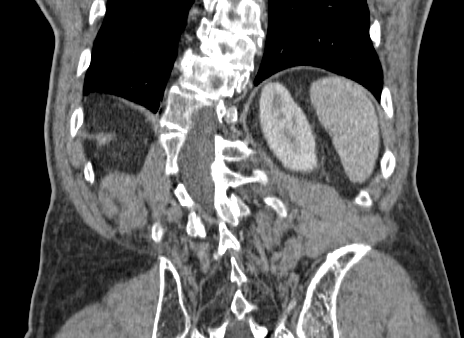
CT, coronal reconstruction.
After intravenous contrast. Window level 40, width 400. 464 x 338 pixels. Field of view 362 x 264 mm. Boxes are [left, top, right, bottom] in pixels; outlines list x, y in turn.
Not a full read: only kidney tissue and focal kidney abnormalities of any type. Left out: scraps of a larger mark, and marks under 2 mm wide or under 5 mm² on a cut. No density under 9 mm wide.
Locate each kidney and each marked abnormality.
The right kidney is not seen on this cut. Left kidney [258, 81, 318, 173].
No focal abnormality is marked in the left kidney on this image.